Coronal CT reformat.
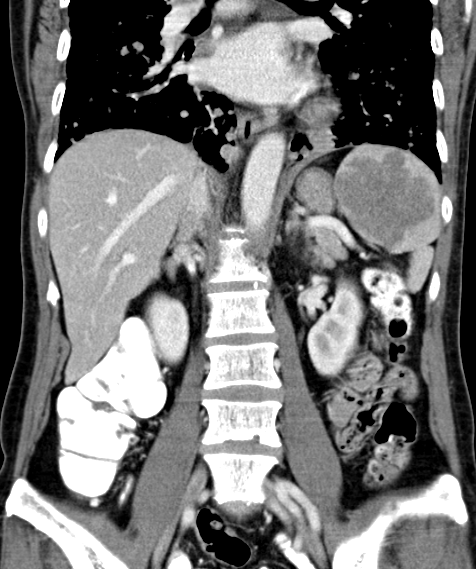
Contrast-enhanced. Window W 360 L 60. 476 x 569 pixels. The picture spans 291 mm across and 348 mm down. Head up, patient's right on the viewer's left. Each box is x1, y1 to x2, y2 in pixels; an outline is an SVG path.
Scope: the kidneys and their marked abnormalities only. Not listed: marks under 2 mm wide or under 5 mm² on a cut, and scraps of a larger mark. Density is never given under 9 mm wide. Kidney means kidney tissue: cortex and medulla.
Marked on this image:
The right renal parenchyma is at x1=148 y1=297 x2=190 y2=364. Left kidney x1=305 y1=279 x2=364 y2=377.
No lesion is recorded in the right kidney on this cut.